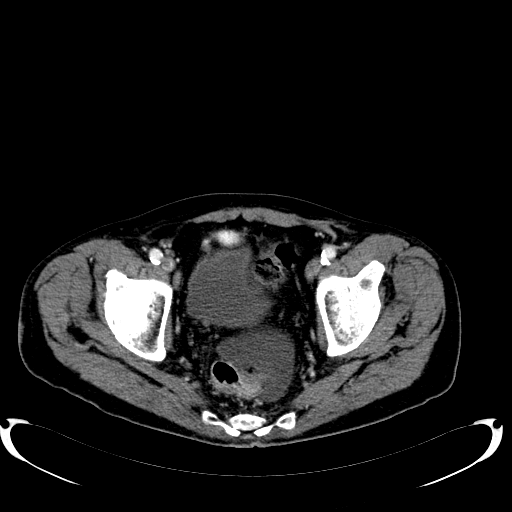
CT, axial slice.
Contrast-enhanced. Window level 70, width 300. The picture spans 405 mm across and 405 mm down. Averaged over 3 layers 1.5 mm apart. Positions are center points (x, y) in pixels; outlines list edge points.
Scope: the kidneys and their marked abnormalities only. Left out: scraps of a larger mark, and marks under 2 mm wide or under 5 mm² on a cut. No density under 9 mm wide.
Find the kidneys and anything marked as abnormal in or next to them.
The slice lies below the level of the kidney, by roughly 12 cm; no kidney tissue is cut.